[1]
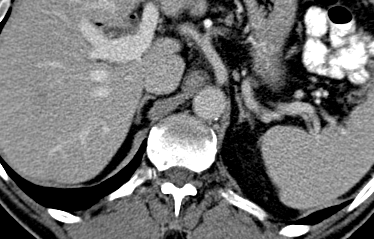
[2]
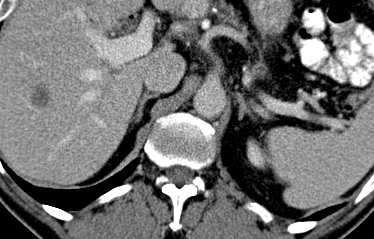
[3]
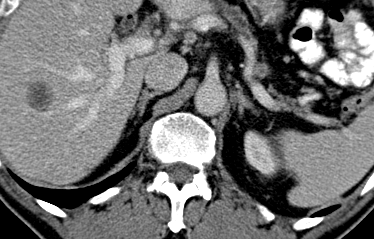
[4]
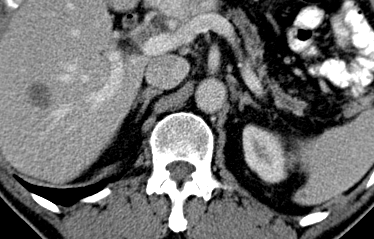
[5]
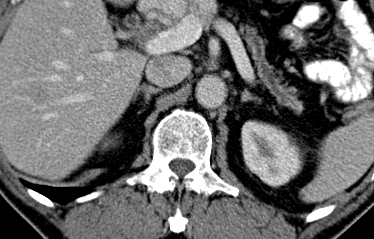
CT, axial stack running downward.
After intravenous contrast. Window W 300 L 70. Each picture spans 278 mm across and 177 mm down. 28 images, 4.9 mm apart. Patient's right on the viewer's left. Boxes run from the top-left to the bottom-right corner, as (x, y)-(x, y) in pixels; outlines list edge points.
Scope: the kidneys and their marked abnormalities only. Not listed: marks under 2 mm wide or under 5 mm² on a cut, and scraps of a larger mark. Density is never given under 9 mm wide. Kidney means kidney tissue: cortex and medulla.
The left kidney comes into view on image 2. Image 2: left kidney (245, 137)-(267, 168). Images 1 to 5: no lesion recorded.
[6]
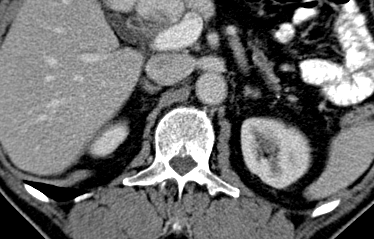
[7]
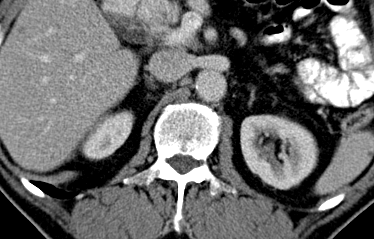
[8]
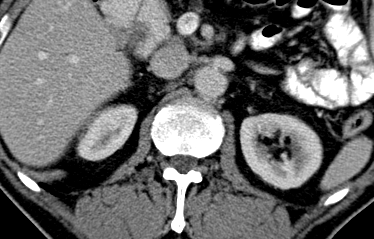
Right kidney: first seen on image 6. On image 7, right kidney (80, 108)-(134, 161) and left kidney (239, 113)-(318, 191). No lesion is marked on images 6 to 8.
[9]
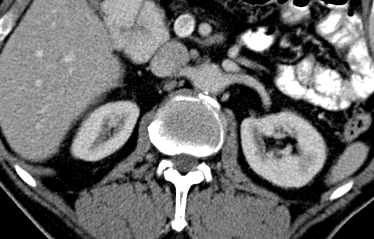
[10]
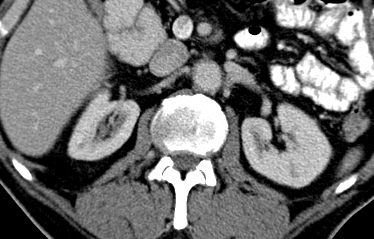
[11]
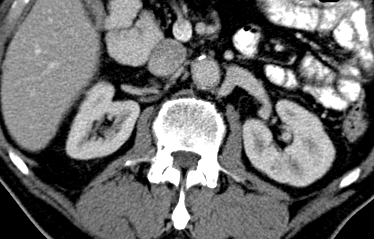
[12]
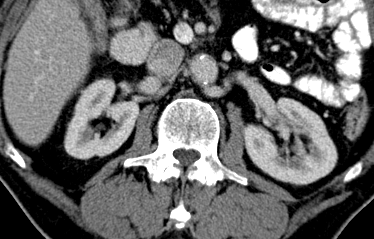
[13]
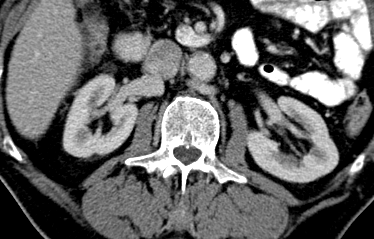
On image 10, right kidney (66, 89)-(142, 163) and left kidney (240, 102)-(334, 189). A lesion on the right continues beyond image 13.
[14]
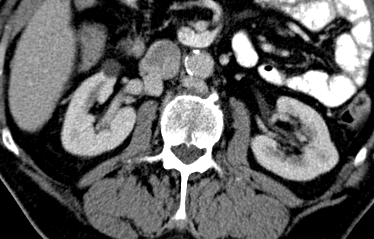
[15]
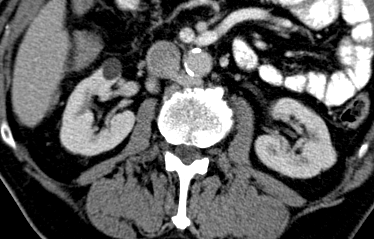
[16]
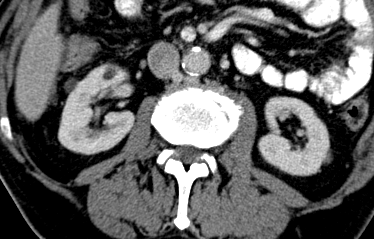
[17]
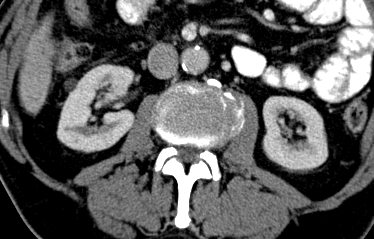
Image 17: right kidney outline (103, 64) (125, 66) (134, 73) (135, 80) (130, 86) (124, 89) (120, 89) (116, 85) (111, 83) (108, 83) (97, 92) (93, 98) (92, 104) (90, 106) (90, 113) (85, 123) (86, 130) (91, 134) (97, 133) (101, 129) (102, 119) (106, 115) (121, 109) (129, 109) (133, 111) (135, 113) (136, 121) (119, 141) (102, 151) (88, 152) (72, 150) (67, 145) (62, 145) (61, 143) (60, 144) (59, 140) (57, 139) (57, 128) (60, 119) (60, 114) (67, 98) (76, 88) (79, 80) (86, 73) (95, 70) (100, 66) (103, 66) and left kidney (261, 93)-(330, 174). 18 mm lesion of the right kidney, anterior interpolar region, seen from image 13 to 16; on image 15 it is at outline (110, 58) (118, 58) (119, 59) (121, 63) (122, 74) (119, 78) (116, 78) (113, 80) (106, 80) (103, 77) (102, 63); mean about 10 HU, near water density. Lesion of the right kidney, anterolateral interpolar region, 12 mm, on images 16 to 17, widest on image 16 at (64, 77)-(80, 95); average density 10 HU, near water density.
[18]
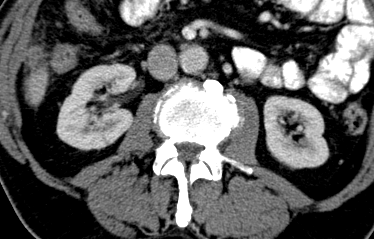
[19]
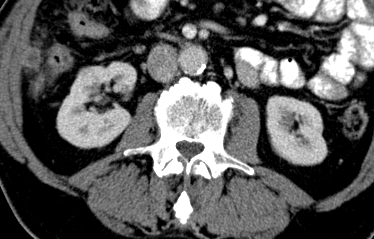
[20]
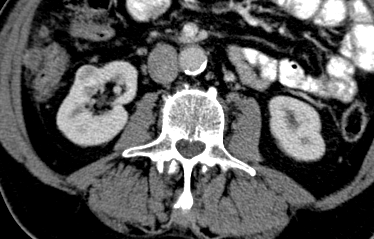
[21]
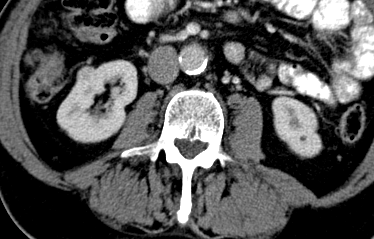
Image 18: right kidney (55, 62)-(138, 152) and left kidney (262, 93)-(331, 170). Lesion of the right kidney, anterior lower pole, 10 mm, seen from image 20 to 21; on image 20 it is at (79, 66)-(94, 80).
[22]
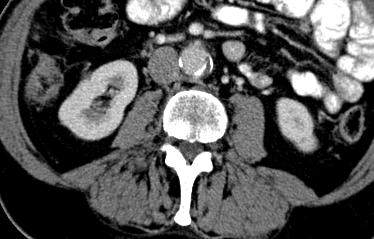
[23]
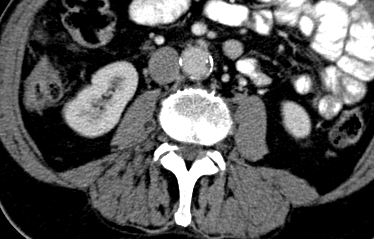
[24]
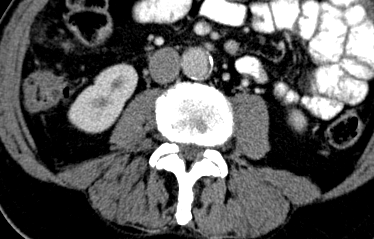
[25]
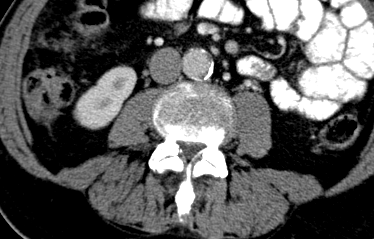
Image 22: right kidney (57, 58)-(140, 142) and left kidney (276, 96)-(319, 153). Left kidney: last seen on image 24.
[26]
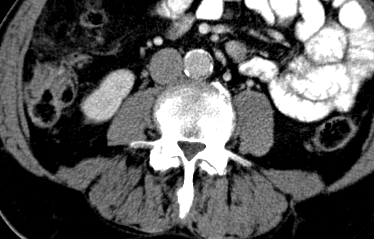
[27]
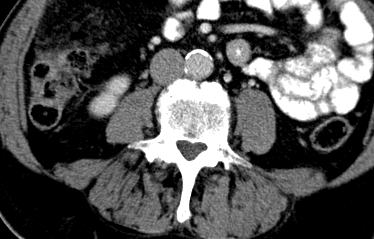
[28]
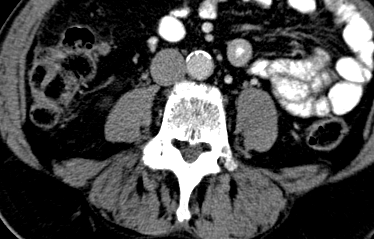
On image 27, right kidney (87, 73)-(132, 119). No lesion is marked on images 26 to 28. Right kidney: last seen on image 27.
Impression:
The right kidney measures about 12 cm from pole to pole (tissue volume about 180 mL), with three marked lesions seen on these images.
Left kidney: about 12.5 cm long, about 180 mL of kidney tissue, no marked lesions.